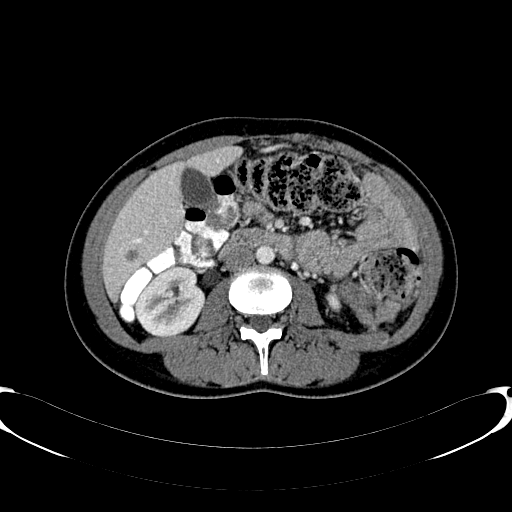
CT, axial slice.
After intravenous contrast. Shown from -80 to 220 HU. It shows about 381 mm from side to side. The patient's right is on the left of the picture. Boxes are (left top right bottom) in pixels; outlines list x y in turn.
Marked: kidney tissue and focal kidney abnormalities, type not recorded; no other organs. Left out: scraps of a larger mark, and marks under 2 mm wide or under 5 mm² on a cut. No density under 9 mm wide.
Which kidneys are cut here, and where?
The right renal parenchyma is at (134 266 206 337). Left kidney tissue: (324 290 342 313).
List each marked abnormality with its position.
- The left kidney has an abnormality of 46 x 18 mm, outline (341 282 347 282 350 288 353 283 356 283 366 290 372 302 375 305 375 316 372 320 377 324 378 327 376 330 379 332 368 333 363 326 362 320 358 317 357 314 350 306 347 306 343 299 343 295 340 291); about 50 HU inside, hypodense to the adjacent parenchyma (115 HU).
No abnormality is recorded in the right kidney on this cut.